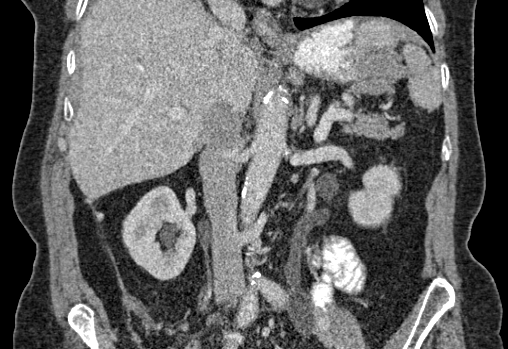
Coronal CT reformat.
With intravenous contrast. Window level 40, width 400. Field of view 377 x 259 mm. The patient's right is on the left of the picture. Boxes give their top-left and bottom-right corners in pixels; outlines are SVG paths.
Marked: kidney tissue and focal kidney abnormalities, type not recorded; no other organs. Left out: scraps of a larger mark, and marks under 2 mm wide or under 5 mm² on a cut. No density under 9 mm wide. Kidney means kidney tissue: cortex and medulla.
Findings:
Right kidney tissue: x1=120 y1=185 x2=198 y2=282. Left kidney x1=346 y1=163 x2=401 y2=227.
No lesion is recorded in either kidney on this cut.